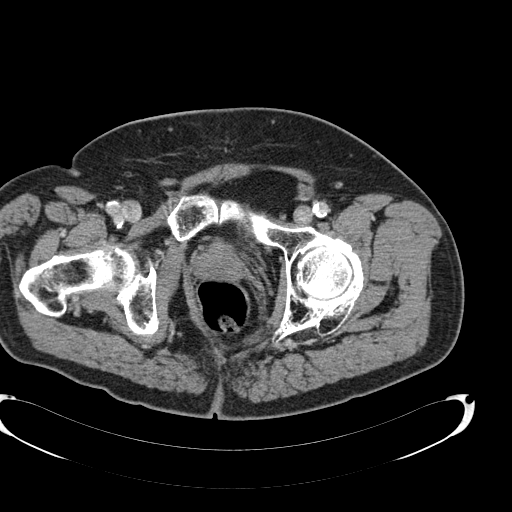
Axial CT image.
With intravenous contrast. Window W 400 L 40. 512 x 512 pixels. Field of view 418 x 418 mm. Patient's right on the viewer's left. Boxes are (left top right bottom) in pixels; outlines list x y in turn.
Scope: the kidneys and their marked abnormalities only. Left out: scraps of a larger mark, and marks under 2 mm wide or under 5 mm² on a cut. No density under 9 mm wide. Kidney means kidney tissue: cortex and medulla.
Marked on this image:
This slice is about 15 cm below the level of the kidneys and shows no kidney.